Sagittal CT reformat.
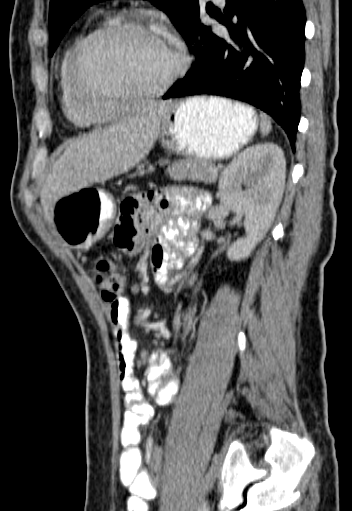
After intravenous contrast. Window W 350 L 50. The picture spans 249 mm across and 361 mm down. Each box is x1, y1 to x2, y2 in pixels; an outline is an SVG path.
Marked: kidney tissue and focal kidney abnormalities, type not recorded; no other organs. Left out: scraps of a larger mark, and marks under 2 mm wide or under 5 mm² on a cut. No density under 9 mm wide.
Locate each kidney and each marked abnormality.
The left renal parenchyma is at x1=216 y1=140 x2=288 y2=263.
The left kidney shows no marked abnormality here.